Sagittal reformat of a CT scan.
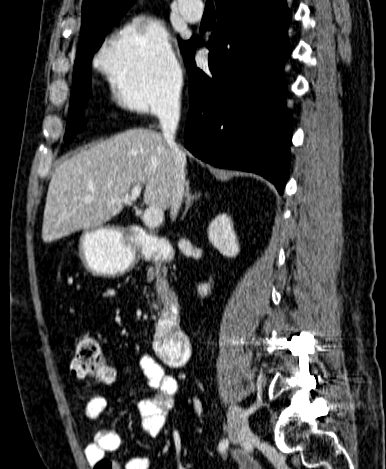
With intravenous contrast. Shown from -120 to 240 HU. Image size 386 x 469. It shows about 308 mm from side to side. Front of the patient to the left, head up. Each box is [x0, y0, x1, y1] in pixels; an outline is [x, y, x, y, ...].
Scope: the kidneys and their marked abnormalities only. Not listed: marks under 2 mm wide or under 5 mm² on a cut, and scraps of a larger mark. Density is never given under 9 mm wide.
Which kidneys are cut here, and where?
Right kidney tissue: in two parts, [196, 283, 211, 299] and outline [220, 214, 226, 214, 232, 222, 234, 234, 237, 239, 238, 244, 238, 252, 235, 255, 224, 255, 217, 248, 215, 248, 209, 240, 209, 225, 213, 221, 214, 218].
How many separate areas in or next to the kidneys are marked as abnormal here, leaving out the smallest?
None.
No focal abnormality is marked in the right kidney on this image.